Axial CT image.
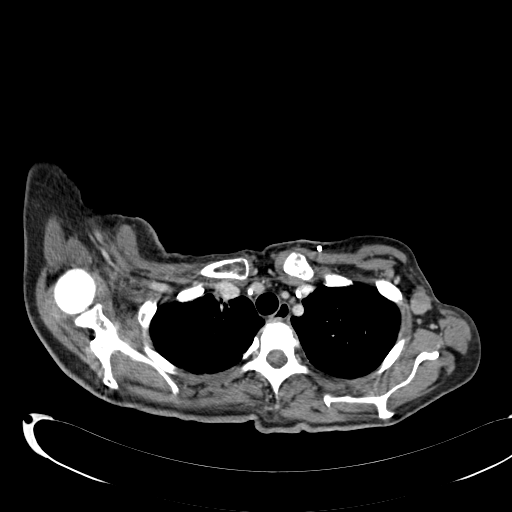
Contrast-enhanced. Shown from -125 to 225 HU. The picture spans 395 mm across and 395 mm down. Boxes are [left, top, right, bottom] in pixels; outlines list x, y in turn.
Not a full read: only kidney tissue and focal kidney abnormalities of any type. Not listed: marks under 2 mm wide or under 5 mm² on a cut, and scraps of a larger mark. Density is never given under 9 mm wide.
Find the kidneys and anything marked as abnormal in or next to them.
The slice lies above the level of the kidneys, by about 18 cm; no kidney tissue is cut.